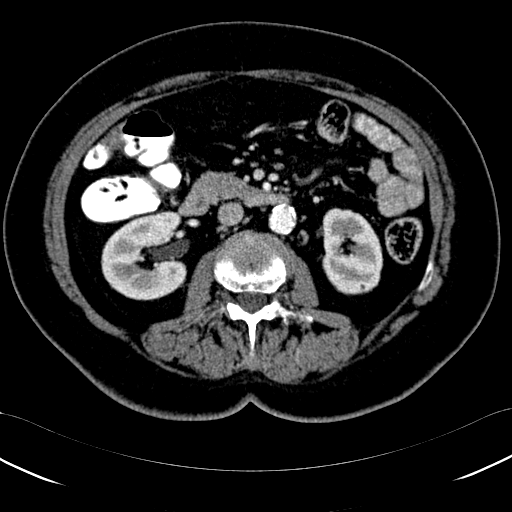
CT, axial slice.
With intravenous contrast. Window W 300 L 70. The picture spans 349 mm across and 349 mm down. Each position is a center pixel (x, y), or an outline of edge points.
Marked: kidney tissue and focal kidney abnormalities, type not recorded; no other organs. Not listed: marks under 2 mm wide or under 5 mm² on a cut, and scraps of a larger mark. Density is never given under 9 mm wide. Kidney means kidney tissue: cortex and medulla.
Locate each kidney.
Right kidney tissue: outline (167, 211) (170, 213) (175, 213) (179, 217) (178, 227) (173, 231) (172, 238) (169, 241) (164, 242) (163, 244) (152, 244) (143, 246) (141, 249) (142, 260) (140, 260) (136, 264) (136, 265) (140, 268) (148, 268) (149, 270) (152, 270) (156, 264) (169, 263) (170, 261) (176, 261) (177, 263) (182, 263) (185, 266) (185, 280) (178, 289) (156, 299) (135, 299) (131, 298) (130, 296) (122, 295) (118, 290) (114, 289) (110, 285) (109, 281) (104, 276) (104, 272) (102, 271) (101, 256) (104, 246) (106, 245) (107, 241) (111, 236) (126, 224) (134, 222) (135, 220) (138, 220) (138, 218) (143, 218) (148, 215) (166, 213), cut through its mid portion. Left kidney tissue: outline (333, 208) (339, 208) (340, 210) (351, 210) (359, 214) (360, 216) (364, 217) (373, 227) (374, 231) (376, 232) (378, 240) (380, 241) (383, 254) (383, 267) (380, 274) (380, 280) (378, 281) (378, 285) (370, 292) (362, 292) (357, 293) (356, 295) (348, 295) (347, 293) (340, 292) (339, 290) (334, 288) (330, 281) (327, 279) (326, 272) (323, 268) (323, 257) (326, 253) (326, 249) (324, 248) (323, 220) (327, 211) (332, 210).
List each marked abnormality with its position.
- Focal abnormality of the left kidney, at center (362, 287); smaller than 5 mm in this plane.
The right kidney shows no marked focal abnormality here.